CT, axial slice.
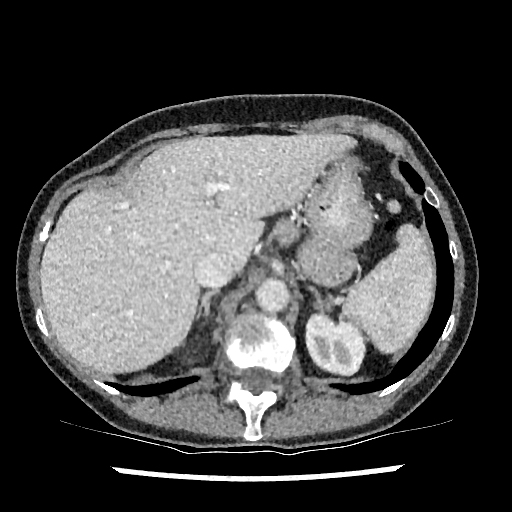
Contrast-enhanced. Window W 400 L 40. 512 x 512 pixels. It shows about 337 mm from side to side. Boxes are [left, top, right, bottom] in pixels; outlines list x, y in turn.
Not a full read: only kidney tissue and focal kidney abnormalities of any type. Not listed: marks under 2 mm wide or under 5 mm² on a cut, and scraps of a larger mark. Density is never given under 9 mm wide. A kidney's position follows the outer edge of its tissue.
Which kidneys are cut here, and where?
The right kidney ends at about this level. Left kidney [305, 312, 367, 379], at the level of its upper third.
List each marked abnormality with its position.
No lesion is recorded in the left kidney on this cut.